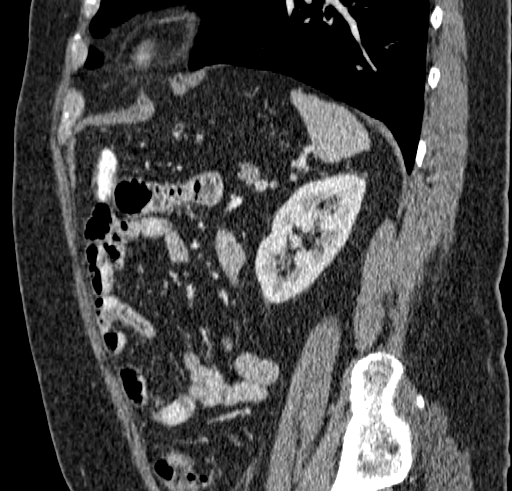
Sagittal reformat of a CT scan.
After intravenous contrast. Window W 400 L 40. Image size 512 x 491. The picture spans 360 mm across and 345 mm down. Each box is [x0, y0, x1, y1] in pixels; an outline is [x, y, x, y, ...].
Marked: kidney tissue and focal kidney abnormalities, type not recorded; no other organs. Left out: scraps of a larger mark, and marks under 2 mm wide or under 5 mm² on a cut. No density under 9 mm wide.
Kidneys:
Left kidney tissue: outline [343, 173, 354, 173, 356, 175, 360, 175, 366, 180, 366, 191, 361, 202, 356, 221, 346, 240, 346, 243, 333, 258, 330, 264, 321, 272, 319, 277, 304, 292, 301, 292, 288, 299, 285, 303, 268, 303, 257, 281, 255, 262, 260, 244, 272, 231, 272, 224, 276, 216, 276, 213, 280, 207, 284, 205, 289, 198, 304, 184, 310, 183, 315, 179, 323, 179, 325, 177, 330, 177, 331, 175, 341, 175].
No focal lesion is recorded in the left kidney on this cut.